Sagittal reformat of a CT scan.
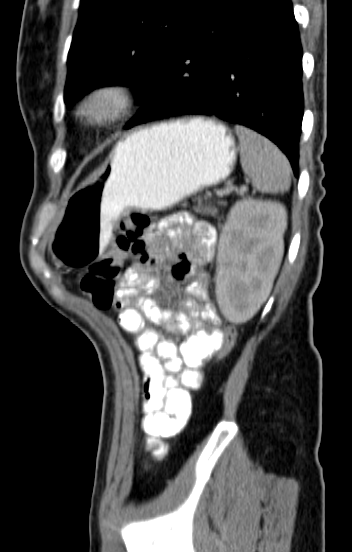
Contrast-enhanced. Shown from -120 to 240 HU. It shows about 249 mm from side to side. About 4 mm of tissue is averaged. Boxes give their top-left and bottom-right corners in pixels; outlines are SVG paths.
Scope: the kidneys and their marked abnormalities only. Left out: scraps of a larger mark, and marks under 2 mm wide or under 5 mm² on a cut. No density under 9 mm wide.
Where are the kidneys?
Left kidney x1=213 y1=197 x2=289 y2=327.
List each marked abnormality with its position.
No lesion is recorded in the left kidney on this cut.